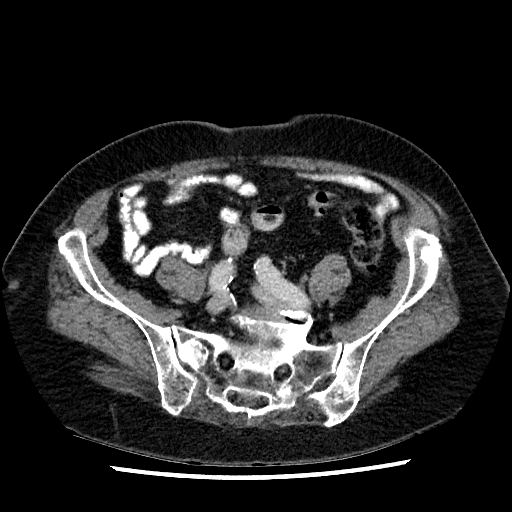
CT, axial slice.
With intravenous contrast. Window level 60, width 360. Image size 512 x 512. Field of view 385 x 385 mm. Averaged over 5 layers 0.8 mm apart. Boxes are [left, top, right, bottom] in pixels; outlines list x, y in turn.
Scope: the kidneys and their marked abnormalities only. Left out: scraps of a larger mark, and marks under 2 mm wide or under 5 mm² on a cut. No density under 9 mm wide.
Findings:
The slice lies below the level of the kidneys, by about 8 cm; no kidney tissue is cut.